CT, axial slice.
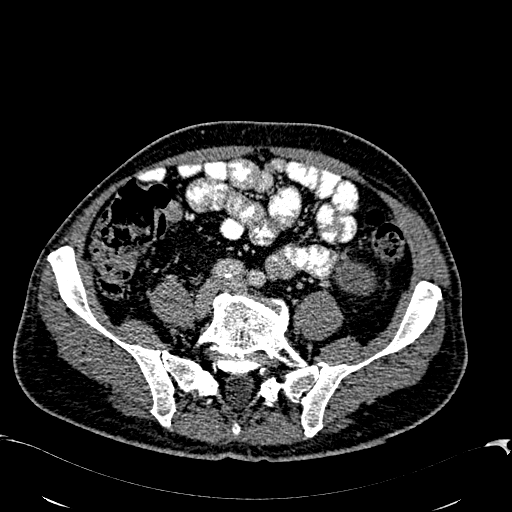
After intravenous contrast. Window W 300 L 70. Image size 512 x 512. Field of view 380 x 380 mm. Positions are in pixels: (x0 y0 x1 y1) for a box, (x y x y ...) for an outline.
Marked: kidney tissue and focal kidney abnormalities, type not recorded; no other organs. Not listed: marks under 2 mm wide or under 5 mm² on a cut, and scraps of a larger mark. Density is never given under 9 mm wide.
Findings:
No right kidney on this image. On the left, this cut meets only the lesion; it joins the kidney tissue on other slices.
- 30 by 22 mm lesion of the left kidney, at (337 261 377 295); mean about 35 HU.